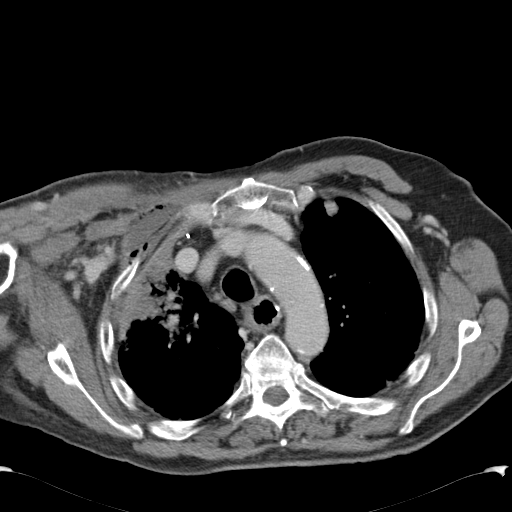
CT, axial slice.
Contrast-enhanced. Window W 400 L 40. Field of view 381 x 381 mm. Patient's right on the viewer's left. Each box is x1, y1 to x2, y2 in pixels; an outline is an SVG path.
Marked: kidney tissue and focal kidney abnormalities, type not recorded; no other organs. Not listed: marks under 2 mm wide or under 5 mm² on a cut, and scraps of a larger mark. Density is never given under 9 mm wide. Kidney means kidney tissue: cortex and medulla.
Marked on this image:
The slice lies above the level of the kidneys, by about 20 cm; no kidney tissue is cut.